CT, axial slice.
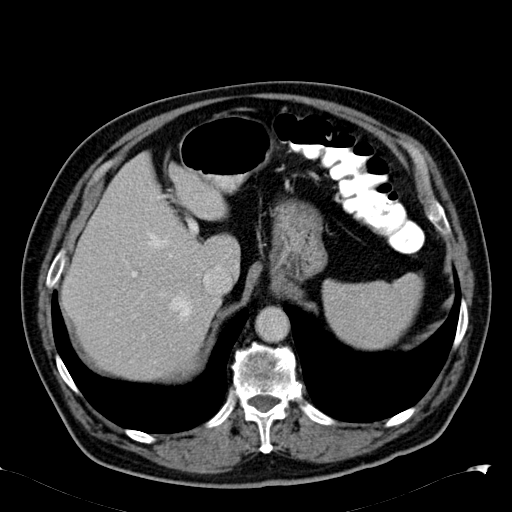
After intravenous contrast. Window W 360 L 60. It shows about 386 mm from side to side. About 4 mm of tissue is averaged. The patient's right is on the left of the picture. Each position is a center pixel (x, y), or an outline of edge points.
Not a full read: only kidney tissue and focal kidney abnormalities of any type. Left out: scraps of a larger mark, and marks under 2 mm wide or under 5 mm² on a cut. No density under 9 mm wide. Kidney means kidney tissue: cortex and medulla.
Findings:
No kidney is on this slice, which lies about 4 cm above the level of the kidney.